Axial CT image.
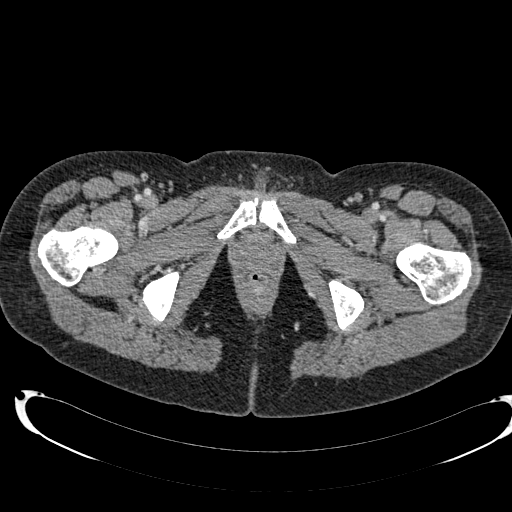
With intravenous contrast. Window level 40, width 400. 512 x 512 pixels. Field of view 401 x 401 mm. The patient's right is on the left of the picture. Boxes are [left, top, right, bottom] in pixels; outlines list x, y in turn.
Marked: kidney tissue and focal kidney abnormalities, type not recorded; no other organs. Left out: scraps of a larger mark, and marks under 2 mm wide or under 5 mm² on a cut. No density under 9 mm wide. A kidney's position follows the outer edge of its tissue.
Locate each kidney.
The slice lies below the level of the kidneys, by about 17 cm; no kidney tissue is cut.
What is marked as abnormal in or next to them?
None.